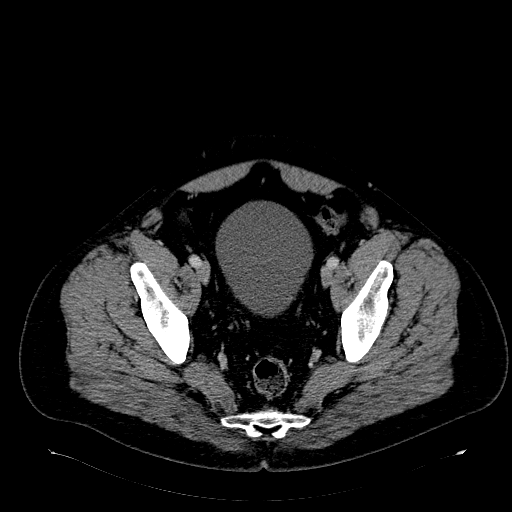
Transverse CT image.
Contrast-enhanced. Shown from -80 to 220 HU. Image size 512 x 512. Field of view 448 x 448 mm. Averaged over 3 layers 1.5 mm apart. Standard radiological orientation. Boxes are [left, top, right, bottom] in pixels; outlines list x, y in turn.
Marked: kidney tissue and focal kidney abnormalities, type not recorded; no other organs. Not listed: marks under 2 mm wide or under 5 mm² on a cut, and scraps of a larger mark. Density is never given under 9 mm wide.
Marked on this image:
The slice lies below the level of the kidneys, by roughly 16 cm; no kidney tissue is cut.